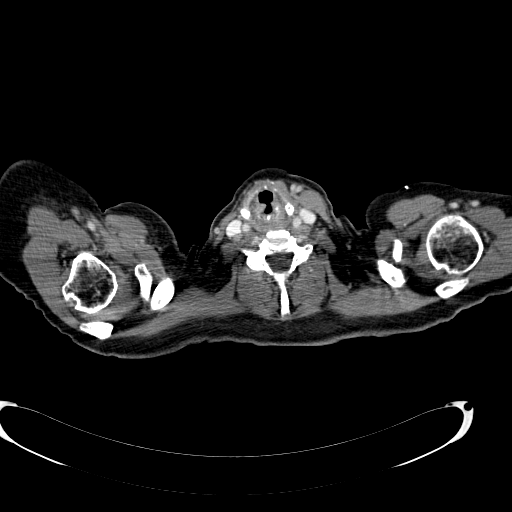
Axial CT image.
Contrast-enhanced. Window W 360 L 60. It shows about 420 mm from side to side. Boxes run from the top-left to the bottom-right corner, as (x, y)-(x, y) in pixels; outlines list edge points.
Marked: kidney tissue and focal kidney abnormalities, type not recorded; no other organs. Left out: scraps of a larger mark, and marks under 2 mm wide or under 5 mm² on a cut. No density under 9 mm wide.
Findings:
The slice lies above the level of the kidneys, by roughly 27 cm; no kidney tissue is cut.